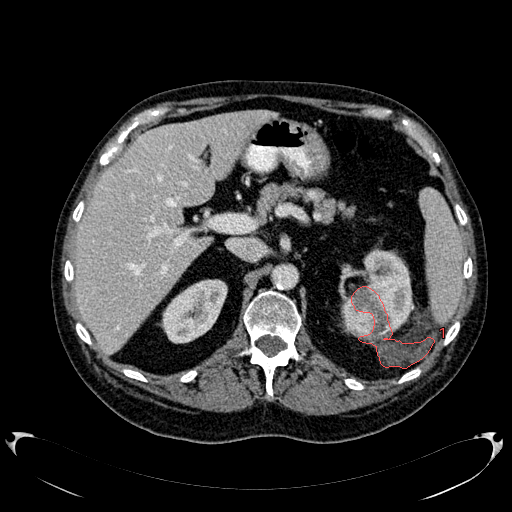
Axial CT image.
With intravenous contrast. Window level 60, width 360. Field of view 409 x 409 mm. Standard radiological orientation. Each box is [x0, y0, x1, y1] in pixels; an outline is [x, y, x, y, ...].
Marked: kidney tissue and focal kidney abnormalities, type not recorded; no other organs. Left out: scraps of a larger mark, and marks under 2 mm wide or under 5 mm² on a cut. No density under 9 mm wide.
Right kidney tissue: outline [203, 280, 222, 280, 227, 284, 227, 298, 224, 301, 217, 322, 207, 333, 201, 335, 200, 337, 195, 338, 194, 340, 186, 343, 176, 344, 169, 339, 163, 327, 164, 312, 175, 297, 177, 297, 185, 289, 191, 287, 193, 284, 202, 282], cut through its upper third. Left kidney tissue: in three parts, outline [347, 298, 353, 298, 353, 302, 357, 309, 364, 311, 370, 311, 374, 314, 376, 319, 376, 326, 374, 332, 370, 336, 358, 339, 343, 322, 342, 316, 340, 315, 340, 304], outline [378, 249, 384, 250, 385, 252, 392, 252, 396, 254, 399, 258, 401, 258, 404, 264, 406, 265, 409, 277, 411, 278, 411, 312, 409, 313, 406, 322, 394, 333, 390, 332, 386, 321, 386, 315, 383, 311, 382, 305, 378, 297, 366, 288, 371, 281, 369, 280, 366, 272, 364, 259, 373, 250] and outline [418, 312, 425, 313, 433, 323, 436, 331, 435, 340, 434, 341, 430, 339, 428, 339, 421, 344, 415, 344, 414, 345, 402, 345, 400, 344, 400, 341, 413, 328, 415, 323, 416, 314].
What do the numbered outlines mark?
1. The left kidney has a focal lesion of 74 x 40 mm, posterior part, about 35 HU inside, hypodense to the adjacent parenchyma (115 HU).